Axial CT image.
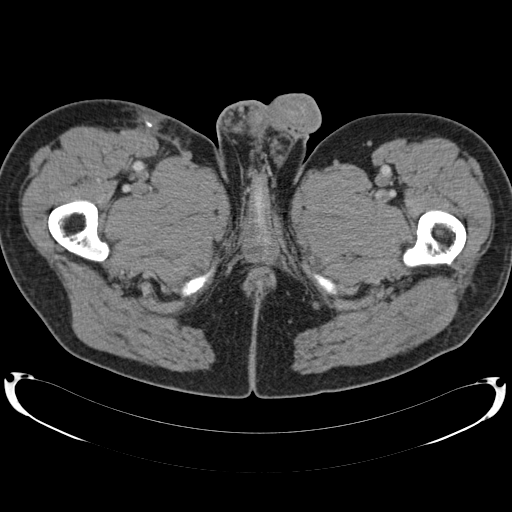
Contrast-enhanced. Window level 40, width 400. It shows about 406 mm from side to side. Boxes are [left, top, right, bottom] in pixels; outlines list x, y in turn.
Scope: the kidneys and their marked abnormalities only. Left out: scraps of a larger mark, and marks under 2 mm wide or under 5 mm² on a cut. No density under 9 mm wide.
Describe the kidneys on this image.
The slice lies below the level of the kidneys, by about 26 cm; no kidney tissue is cut.